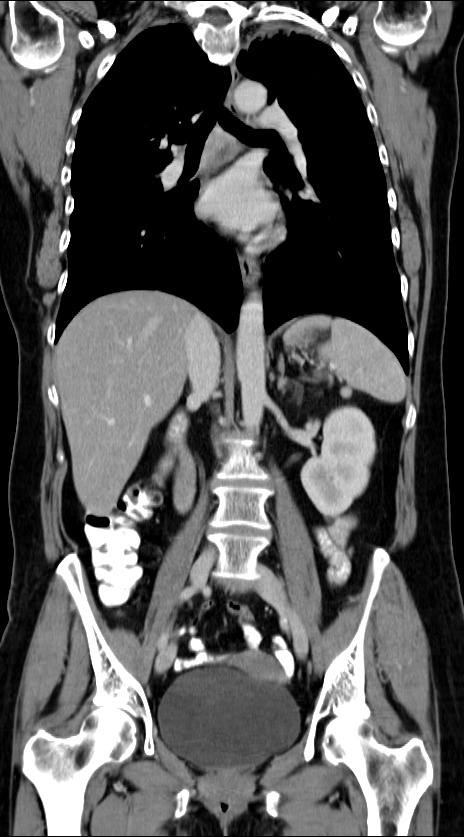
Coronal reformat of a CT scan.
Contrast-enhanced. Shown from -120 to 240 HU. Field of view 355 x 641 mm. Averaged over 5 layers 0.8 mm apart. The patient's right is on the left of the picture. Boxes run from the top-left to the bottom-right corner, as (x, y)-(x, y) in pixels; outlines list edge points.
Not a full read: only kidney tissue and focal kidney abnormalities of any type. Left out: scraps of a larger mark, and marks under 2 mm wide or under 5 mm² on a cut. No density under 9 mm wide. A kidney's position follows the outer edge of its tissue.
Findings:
The right renal parenchyma is at (158, 454)-(174, 476). The left renal parenchyma is at (299, 405)-(377, 519).
No focal abnormality is recorded in either kidney on this cut.